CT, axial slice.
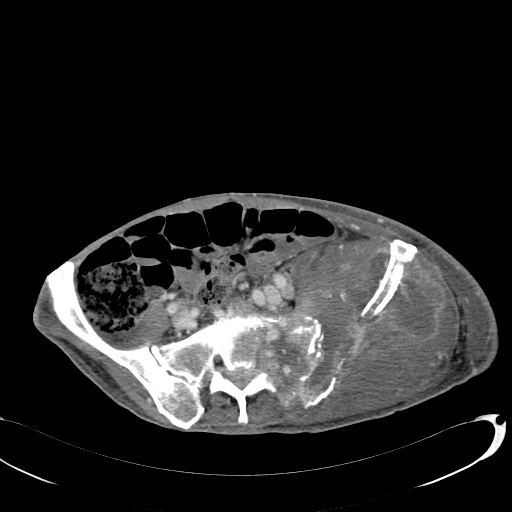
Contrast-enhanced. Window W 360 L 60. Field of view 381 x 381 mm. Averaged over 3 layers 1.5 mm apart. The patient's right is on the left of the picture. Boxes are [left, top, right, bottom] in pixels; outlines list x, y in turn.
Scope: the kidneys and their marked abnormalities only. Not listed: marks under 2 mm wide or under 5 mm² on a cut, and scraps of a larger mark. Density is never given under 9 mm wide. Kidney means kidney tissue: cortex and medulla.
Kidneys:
This slice is about 3 cm below the level of the kidney and shows no kidney.